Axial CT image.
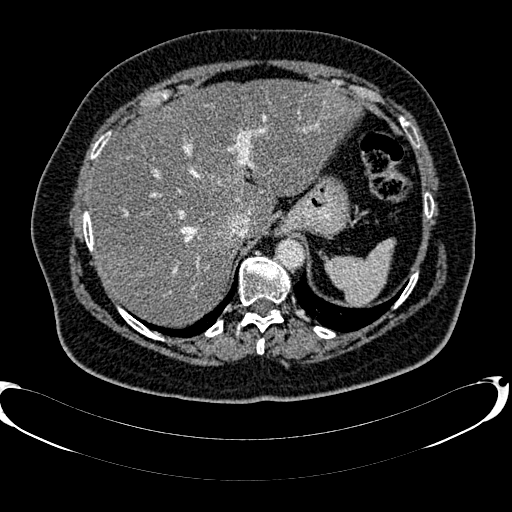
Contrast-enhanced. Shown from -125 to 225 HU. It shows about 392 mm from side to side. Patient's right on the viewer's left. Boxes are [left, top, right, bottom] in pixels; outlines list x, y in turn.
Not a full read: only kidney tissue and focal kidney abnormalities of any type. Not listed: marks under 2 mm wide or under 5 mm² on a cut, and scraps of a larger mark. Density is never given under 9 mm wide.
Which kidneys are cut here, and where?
This slice is about 3 cm above the level of the kidneys and shows no kidney.
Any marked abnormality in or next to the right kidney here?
No.
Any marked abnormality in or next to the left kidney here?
No.